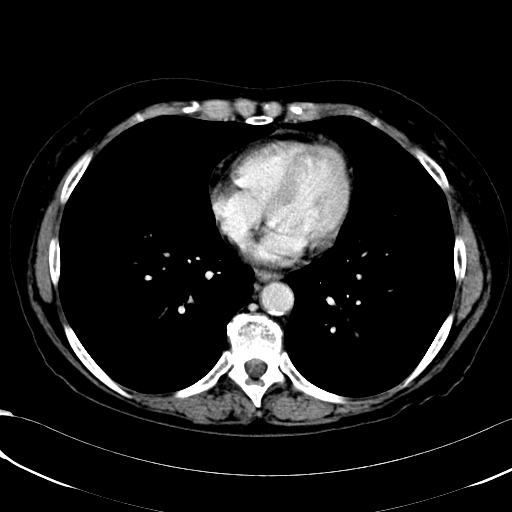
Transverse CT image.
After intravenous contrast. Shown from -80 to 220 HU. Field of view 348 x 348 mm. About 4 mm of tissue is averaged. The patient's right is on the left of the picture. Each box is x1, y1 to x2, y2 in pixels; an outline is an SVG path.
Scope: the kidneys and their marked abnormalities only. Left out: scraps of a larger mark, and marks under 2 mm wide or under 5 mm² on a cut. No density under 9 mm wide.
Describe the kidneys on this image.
The slice lies above the level of the kidneys, by about 9 cm; no kidney tissue is cut.